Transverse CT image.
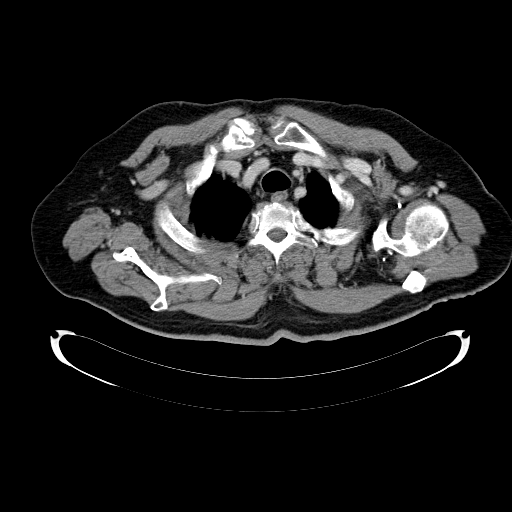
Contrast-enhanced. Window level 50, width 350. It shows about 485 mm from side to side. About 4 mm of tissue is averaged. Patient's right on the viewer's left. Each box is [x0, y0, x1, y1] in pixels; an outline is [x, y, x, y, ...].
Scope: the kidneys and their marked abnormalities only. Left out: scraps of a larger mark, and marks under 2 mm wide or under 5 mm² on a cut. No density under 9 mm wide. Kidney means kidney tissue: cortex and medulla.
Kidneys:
This slice is about 25 cm above the level of the kidneys and shows no kidney.